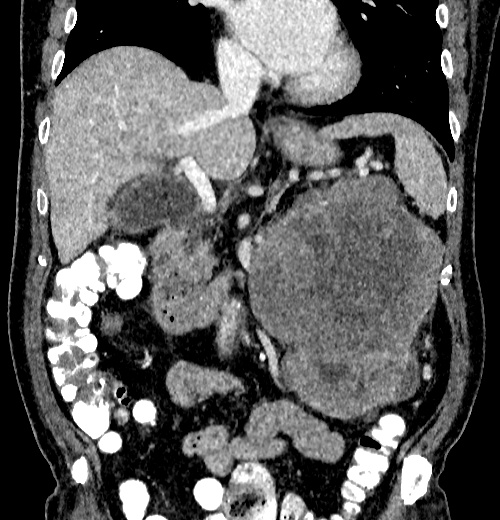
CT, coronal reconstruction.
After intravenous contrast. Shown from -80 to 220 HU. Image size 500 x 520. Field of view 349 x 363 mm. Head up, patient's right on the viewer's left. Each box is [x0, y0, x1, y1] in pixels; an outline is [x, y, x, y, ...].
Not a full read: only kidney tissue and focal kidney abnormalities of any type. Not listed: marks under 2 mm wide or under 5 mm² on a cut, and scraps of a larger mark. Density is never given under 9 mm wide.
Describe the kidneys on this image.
No right kidney tissue is outlined on this cut, only the abnormality. On the left, this cut meets only the abnormality; it joins the kidney tissue on other slices.
Abnormality of the right kidney, 15 x 15 mm, outline [104, 315, 106, 316, 107, 315, 111, 316, 119, 315, 122, 319, 122, 326, 120, 331, 116, 331, 113, 334, 105, 333, 102, 329, 102, 322]. Abnormality of the left kidney, 174 x 133 mm, outline [376, 174, 389, 178, 398, 189, 397, 200, 401, 207, 415, 217, 423, 220, 431, 230, 440, 237, 442, 246, 442, 262, 440, 265, 438, 279, 436, 283, 435, 299, 430, 316, 424, 322, 415, 339, 415, 342, 411, 345, 415, 348, 419, 371, 420, 385, 418, 390, 412, 397, 408, 399, 387, 402, 378, 407, 368, 409, 355, 418, 351, 418, 348, 421, 342, 421, 338, 418, 332, 418, 325, 415, 320, 410, 314, 409, 313, 407, 307, 405, 292, 388, 286, 387, 287, 384, 280, 375, 279, 363, 283, 358, 283, 354, 288, 352, 280, 348, 281, 345, 264, 329, 255, 316, 247, 288, 247, 278, 250, 271, 253, 254, 256, 248, 261, 245, 262, 237, 259, 235, 260, 230, 267, 225, 276, 223, 280, 217, 289, 212, 293, 208, 295, 202, 299, 197, 311, 189, 326, 188, 339, 178, 368, 178]; attenuation near 50 HU.
Summary: two marked abnormalities; the largest, on the left, measures 174 x 133 mm.